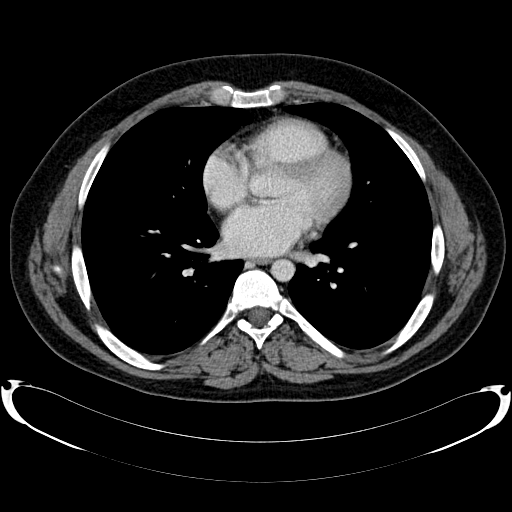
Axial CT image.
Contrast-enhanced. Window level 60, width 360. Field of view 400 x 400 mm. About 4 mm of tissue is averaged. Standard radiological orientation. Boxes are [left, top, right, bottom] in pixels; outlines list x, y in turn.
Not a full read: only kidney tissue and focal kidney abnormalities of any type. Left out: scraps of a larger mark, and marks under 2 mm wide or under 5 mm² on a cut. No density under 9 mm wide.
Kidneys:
The slice lies above the level of the kidneys, by roughly 13 cm; no kidney tissue is cut.